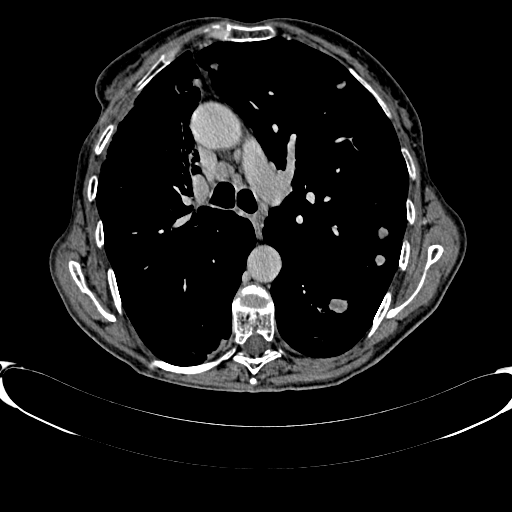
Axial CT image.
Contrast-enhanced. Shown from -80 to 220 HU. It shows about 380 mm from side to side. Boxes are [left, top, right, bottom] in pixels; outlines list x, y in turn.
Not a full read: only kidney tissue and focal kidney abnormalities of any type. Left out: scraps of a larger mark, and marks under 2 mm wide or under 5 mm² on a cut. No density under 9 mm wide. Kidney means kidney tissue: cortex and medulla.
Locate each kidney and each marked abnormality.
The slice lies above the level of the kidneys, by roughly 12 cm; no kidney tissue is cut.